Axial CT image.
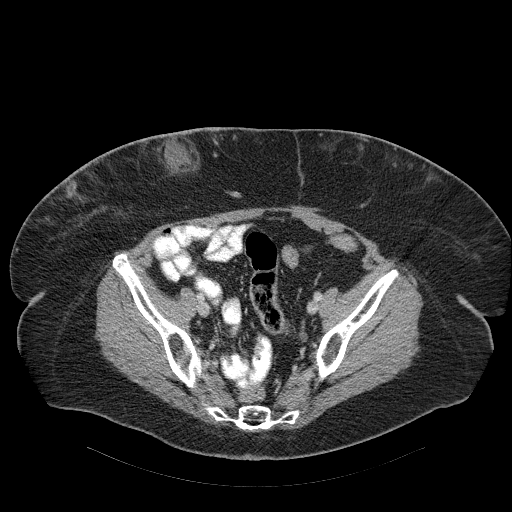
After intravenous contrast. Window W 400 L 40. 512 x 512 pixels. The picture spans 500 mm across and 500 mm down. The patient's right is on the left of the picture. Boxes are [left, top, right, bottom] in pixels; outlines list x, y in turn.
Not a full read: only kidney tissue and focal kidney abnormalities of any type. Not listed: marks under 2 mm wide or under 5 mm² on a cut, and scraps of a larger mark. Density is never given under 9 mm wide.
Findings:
No kidney is on this slice, which lies about 14 cm below the level of the kidneys.